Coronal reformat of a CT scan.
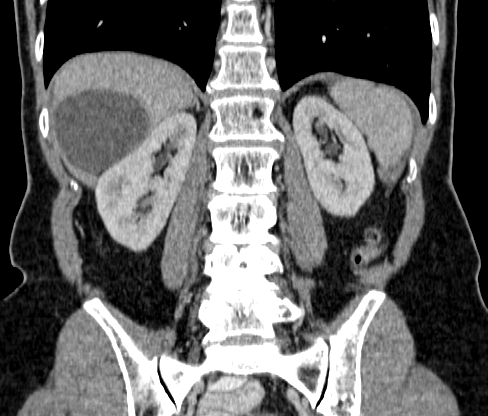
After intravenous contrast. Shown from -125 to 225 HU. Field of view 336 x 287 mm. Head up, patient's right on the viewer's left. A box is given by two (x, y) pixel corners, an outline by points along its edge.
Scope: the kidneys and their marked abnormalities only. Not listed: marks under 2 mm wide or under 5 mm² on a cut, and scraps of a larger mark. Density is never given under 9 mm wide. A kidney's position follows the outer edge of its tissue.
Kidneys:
The right renal parenchyma is at (94, 109)-(199, 252). The left renal parenchyma is at (291, 94)-(376, 220).
No focal abnormality is marked in either kidney on this image.